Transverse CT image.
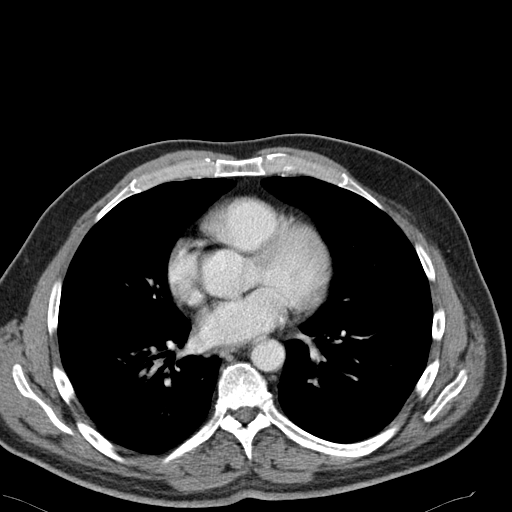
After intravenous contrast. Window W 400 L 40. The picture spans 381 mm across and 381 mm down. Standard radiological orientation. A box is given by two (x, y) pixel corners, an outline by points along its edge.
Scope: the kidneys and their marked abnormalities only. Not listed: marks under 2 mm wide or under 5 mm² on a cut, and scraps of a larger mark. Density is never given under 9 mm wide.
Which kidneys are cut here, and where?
The slice lies above the level of the kidneys, by roughly 12 cm; no kidney tissue is cut.
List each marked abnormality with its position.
None.